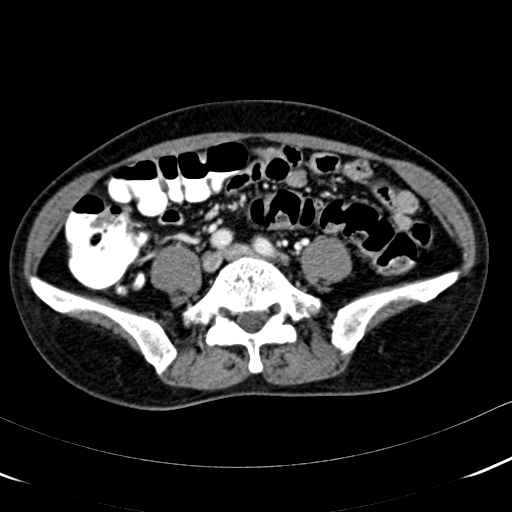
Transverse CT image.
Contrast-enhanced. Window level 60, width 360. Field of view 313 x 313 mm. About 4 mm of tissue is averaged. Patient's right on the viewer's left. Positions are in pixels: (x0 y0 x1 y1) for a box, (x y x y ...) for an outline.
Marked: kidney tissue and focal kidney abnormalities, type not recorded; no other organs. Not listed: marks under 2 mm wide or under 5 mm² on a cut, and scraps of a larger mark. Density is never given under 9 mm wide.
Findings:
No kidney is on this slice, which lies about 5 cm below the level of the kidneys.